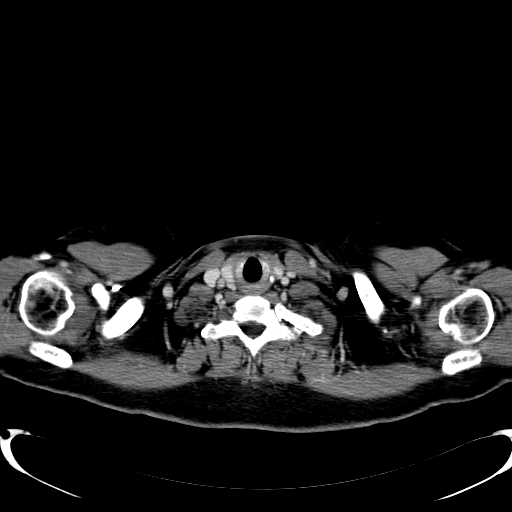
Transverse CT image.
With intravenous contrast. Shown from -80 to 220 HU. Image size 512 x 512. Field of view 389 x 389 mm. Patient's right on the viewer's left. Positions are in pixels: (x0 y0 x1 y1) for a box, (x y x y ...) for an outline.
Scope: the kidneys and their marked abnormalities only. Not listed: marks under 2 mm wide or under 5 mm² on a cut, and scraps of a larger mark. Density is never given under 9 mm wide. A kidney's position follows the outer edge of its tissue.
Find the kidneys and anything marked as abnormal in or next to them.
No kidney is on this slice, which lies about 26 cm above the level of the kidneys.